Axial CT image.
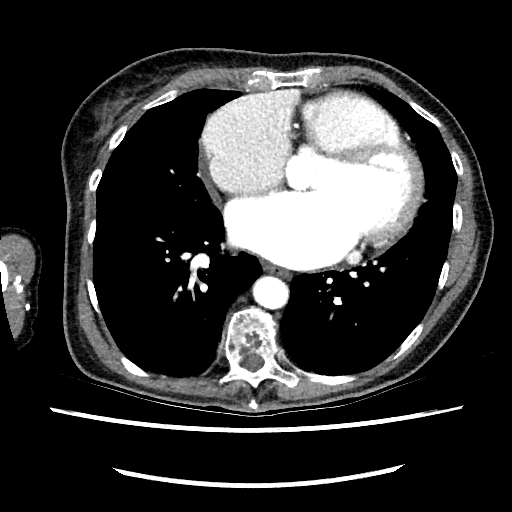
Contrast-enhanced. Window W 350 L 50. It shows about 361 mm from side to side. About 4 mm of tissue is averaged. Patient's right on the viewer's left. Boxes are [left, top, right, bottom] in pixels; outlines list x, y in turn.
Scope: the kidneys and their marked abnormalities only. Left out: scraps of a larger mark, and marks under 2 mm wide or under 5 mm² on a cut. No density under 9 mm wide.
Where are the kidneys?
No kidney is on this slice, which lies about 5 cm above the level of the kidneys.
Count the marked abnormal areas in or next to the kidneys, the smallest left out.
None.